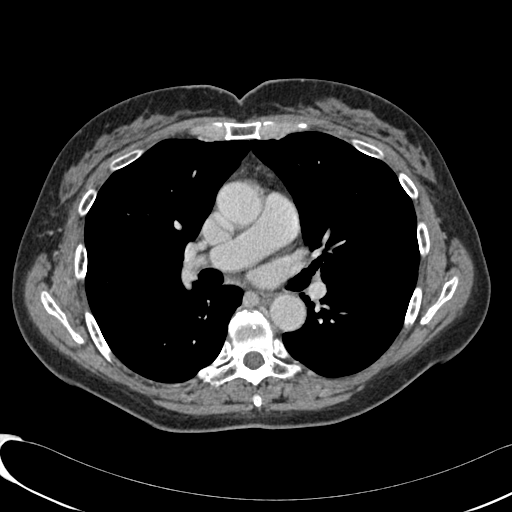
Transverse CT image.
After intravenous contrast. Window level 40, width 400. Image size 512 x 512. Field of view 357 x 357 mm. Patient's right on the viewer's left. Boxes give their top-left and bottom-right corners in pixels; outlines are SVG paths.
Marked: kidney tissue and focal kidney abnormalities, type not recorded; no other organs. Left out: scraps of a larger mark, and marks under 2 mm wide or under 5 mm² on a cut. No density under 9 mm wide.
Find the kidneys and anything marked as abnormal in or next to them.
This slice is roughly 15 cm above the level of the kidneys and shows no kidney.